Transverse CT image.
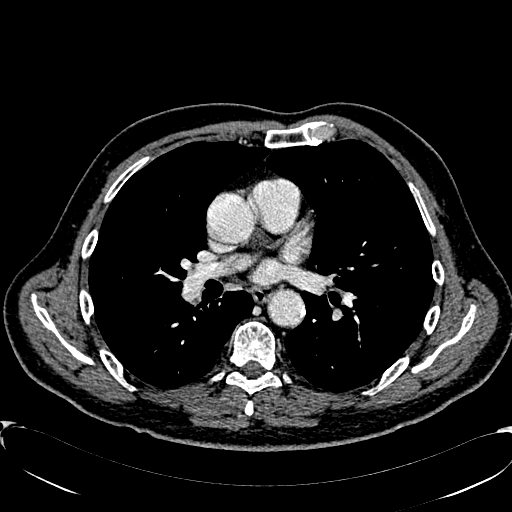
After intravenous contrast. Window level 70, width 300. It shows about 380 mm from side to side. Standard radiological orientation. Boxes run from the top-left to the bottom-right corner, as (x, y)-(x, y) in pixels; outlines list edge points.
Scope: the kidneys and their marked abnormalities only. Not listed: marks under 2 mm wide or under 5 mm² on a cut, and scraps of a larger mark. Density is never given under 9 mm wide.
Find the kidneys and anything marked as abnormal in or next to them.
This slice is about 13 cm above the level of the kidney and shows no kidney.